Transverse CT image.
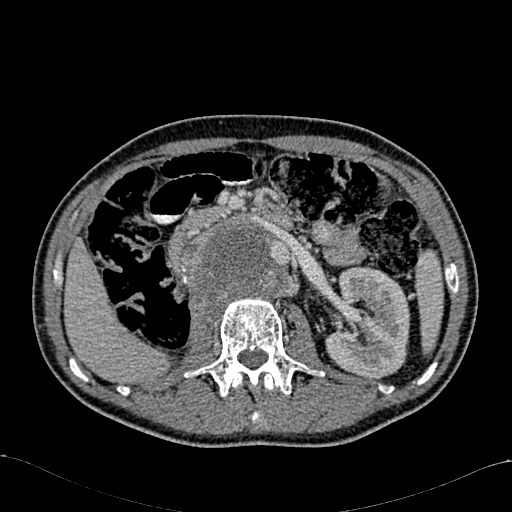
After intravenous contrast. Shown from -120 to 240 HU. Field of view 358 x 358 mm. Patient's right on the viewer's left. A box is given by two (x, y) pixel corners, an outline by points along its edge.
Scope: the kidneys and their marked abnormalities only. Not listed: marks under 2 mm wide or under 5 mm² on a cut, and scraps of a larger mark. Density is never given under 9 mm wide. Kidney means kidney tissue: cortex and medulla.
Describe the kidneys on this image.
There is no right kidney. Left kidney (324, 265)-(412, 381), at the level of its interpolar region.
No focal abnormality is recorded in the left kidney on this cut.